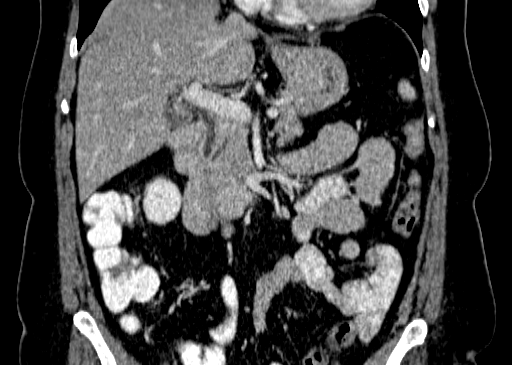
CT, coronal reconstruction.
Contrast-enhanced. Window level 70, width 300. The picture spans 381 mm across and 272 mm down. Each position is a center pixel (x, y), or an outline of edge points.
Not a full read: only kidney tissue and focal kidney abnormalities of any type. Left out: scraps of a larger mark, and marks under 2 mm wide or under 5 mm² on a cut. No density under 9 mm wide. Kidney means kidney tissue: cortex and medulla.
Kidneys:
Right kidney tissue: outline (160, 177) (164, 179) (168, 179) (175, 184) (180, 194) (179, 211) (170, 222) (166, 222) (164, 224) (158, 224) (156, 222) (152, 222) (149, 220) (145, 214) (144, 208) (146, 188) (154, 179) (158, 179). The left kidney is not seen on this cut.